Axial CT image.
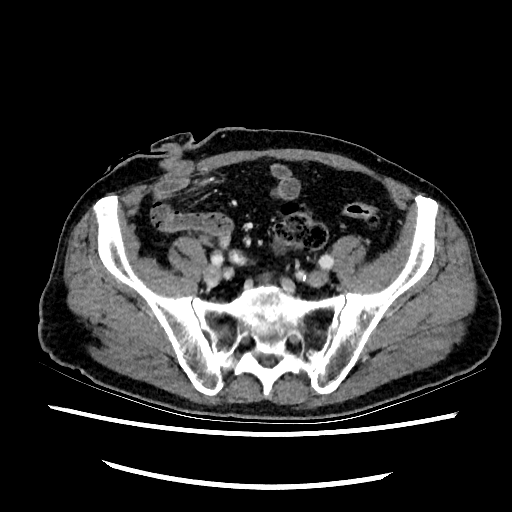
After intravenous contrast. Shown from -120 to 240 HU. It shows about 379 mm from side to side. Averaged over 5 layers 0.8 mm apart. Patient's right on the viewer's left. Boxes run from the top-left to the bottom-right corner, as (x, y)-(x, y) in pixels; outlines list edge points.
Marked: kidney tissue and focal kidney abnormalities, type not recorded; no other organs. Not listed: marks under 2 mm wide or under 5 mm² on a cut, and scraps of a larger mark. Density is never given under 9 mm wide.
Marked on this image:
This slice is about 10 cm below the level of the kidneys and shows no kidney.